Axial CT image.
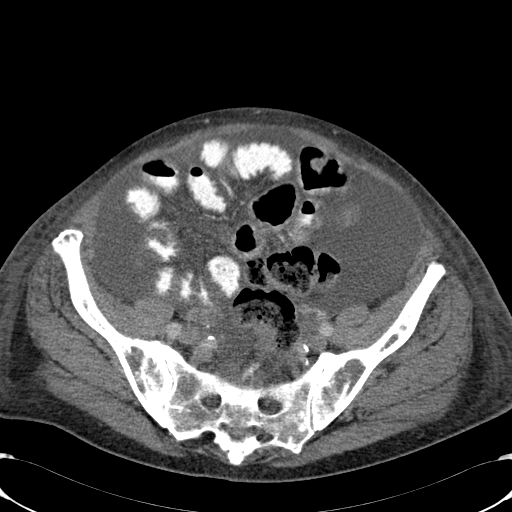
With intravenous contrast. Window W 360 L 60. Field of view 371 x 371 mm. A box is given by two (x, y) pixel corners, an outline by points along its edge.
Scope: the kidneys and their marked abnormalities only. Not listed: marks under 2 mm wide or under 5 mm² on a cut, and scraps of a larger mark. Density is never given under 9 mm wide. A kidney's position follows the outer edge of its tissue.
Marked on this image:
This slice is about 8 cm below the level of the kidneys and shows no kidney.